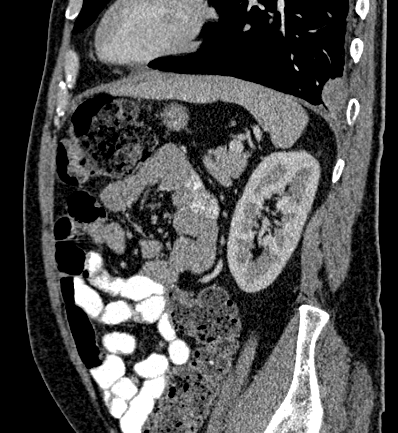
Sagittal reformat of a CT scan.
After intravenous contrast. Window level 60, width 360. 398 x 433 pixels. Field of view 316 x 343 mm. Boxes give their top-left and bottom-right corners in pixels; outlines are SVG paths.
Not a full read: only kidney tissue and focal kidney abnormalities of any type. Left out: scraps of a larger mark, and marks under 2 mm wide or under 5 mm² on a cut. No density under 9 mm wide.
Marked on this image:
The left renal parenchyma is at x1=225 y1=149 x2=323 y2=294.